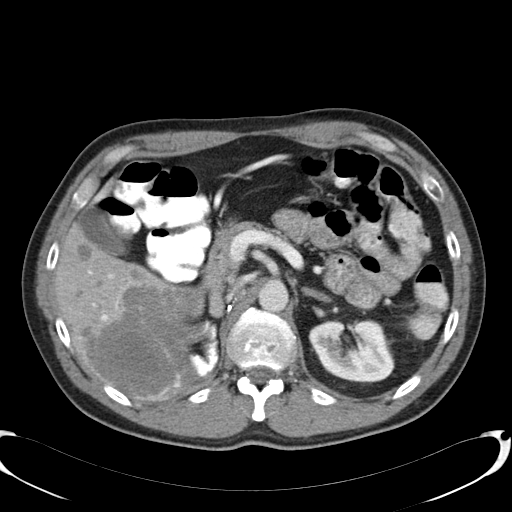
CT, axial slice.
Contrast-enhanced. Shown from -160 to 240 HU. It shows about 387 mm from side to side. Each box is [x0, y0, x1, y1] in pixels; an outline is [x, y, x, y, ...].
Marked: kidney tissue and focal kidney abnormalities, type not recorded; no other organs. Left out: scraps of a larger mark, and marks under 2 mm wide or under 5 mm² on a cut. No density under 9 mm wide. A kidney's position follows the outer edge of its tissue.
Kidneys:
The right renal fossa holds no kidney. Left kidney tissue: outline [328, 321, 336, 321, 337, 323, 343, 324, 343, 332, 340, 334, 340, 340, 331, 337, 327, 339, 326, 345, 327, 350, 329, 352, 334, 352, 339, 349, 343, 349, 345, 353, 351, 351, 352, 349, 359, 348, 359, 341, 357, 340, 355, 332, 356, 323, 360, 323, 361, 321, 373, 321, 374, 323, 380, 325, 382, 331, 384, 332, 386, 344, 388, 345, 390, 355, 393, 359, 394, 366, 392, 373, 381, 381, 360, 382, 347, 380, 346, 378, 335, 376, 334, 374, 325, 369, 324, 366, 321, 364, 318, 354, 312, 347, 310, 333, 312, 329, 315, 327, 317, 327, 320, 324, 327, 323], at the level of its interpolar region.
Focal lesion of the left kidney, medial part, 12 x 12 mm, at [325, 336, 341, 353]; about 65 HU inside, lower than the kidney tissue beside it (about 145 HU).